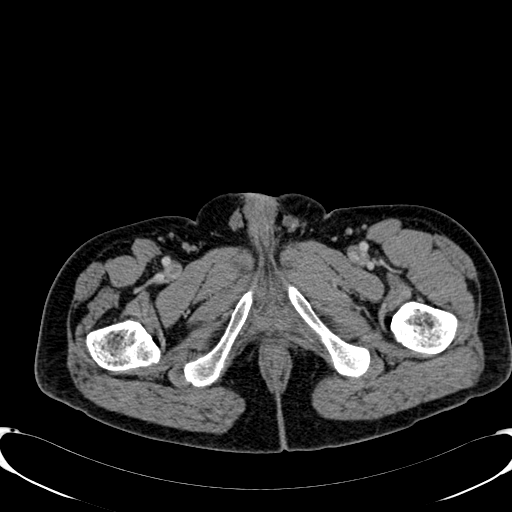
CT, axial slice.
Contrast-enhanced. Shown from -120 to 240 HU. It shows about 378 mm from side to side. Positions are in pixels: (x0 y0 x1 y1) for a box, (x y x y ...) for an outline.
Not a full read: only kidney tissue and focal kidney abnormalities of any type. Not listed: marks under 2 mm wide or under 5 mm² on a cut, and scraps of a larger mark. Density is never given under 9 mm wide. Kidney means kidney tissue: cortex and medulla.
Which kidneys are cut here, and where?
The slice lies below the level of the kidney, by about 20 cm; no kidney tissue is cut.
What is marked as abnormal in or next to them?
None.